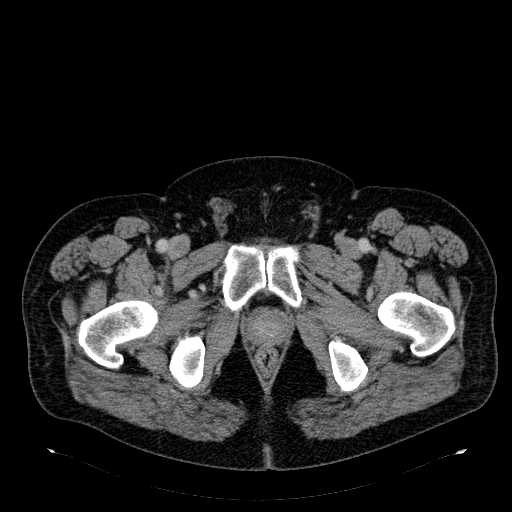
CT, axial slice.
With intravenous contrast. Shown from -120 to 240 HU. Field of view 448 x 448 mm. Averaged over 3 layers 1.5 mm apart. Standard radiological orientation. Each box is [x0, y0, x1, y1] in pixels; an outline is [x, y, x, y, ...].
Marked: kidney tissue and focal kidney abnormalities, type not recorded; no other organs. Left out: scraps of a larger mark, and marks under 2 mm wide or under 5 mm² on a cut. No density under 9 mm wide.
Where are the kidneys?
No kidney is on this slice, which lies roughly 24 cm below the level of the kidneys.
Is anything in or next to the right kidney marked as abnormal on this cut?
No.
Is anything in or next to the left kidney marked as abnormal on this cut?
No.